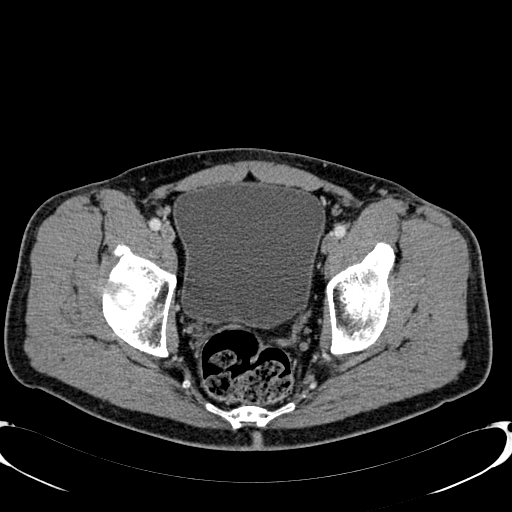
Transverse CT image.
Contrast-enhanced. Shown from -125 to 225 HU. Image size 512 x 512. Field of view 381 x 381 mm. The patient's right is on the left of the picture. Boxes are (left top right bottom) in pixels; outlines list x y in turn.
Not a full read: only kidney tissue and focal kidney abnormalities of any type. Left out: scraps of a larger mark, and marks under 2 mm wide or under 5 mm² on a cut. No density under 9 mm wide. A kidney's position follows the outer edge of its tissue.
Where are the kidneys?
This slice is about 18 cm below the level of the kidneys and shows no kidney.
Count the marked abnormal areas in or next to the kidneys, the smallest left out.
None.